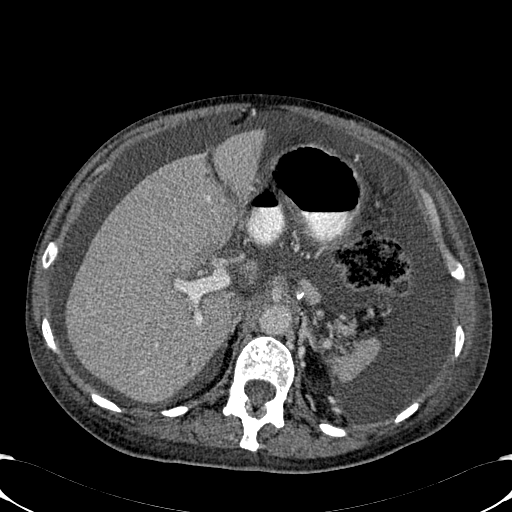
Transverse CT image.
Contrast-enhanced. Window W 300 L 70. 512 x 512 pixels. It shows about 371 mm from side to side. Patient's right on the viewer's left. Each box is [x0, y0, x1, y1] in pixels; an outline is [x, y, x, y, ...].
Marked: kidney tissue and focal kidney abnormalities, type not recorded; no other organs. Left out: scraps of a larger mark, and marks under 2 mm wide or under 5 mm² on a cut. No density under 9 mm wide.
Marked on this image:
No kidney is on this slice, which lies less than 3 cm above the level of the kidneys.